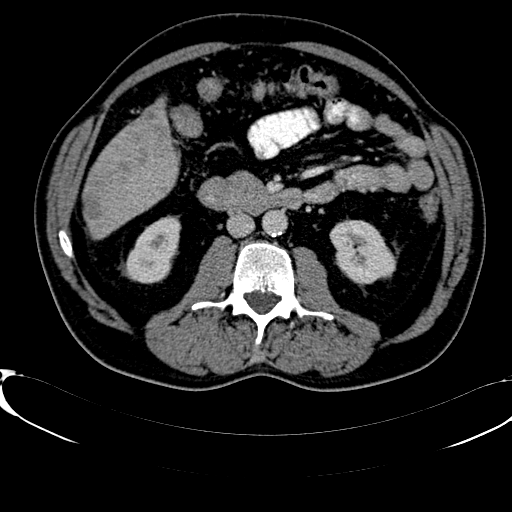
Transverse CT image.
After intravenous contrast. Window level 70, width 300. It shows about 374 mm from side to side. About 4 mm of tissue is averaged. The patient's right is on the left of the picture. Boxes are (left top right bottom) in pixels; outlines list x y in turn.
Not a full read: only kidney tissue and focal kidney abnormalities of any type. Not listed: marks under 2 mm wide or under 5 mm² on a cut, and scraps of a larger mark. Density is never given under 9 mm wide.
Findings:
Right kidney tissue: (124 216 183 285); the slice crosses its lower pole. The left renal parenchyma is at (328 218 398 287), cut through its lower pole.
No lesion is recorded in either kidney on this cut.